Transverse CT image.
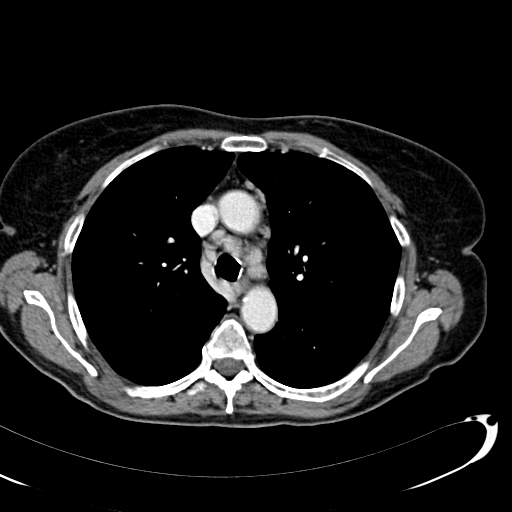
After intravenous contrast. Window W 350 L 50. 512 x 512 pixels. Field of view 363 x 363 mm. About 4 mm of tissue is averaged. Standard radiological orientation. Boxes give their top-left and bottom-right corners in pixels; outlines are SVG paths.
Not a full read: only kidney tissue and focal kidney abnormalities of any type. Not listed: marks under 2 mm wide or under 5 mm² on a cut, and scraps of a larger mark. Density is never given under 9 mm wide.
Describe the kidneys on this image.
No kidney is on this slice, which lies about 18 cm above the level of the kidneys.